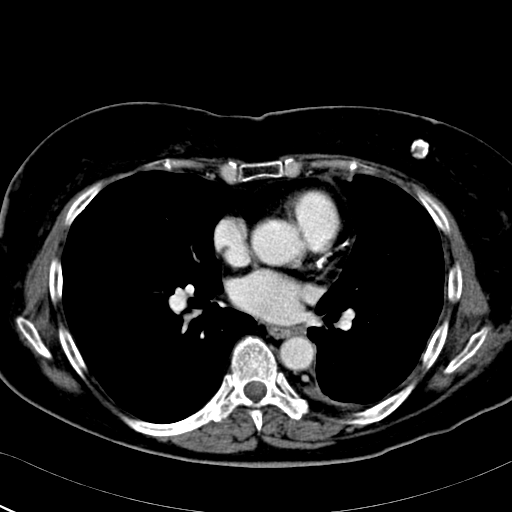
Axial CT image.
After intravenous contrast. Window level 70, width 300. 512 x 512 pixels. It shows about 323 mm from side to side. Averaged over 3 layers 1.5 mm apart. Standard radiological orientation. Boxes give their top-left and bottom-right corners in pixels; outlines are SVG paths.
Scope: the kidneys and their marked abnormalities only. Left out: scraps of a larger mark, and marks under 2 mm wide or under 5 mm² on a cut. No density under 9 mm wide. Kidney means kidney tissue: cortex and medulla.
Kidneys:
No kidney is on this slice, which lies about 12 cm above the level of the kidneys.